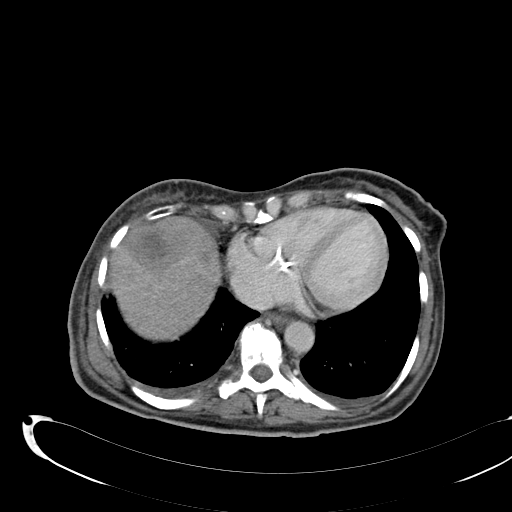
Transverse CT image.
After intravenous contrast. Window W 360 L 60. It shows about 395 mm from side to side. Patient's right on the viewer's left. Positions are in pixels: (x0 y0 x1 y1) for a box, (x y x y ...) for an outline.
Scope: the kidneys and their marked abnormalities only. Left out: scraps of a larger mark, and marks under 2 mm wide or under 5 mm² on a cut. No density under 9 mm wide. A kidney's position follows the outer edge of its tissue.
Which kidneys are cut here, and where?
No kidney is on this slice, which lies roughly 5 cm above the level of the kidneys.
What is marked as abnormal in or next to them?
None.